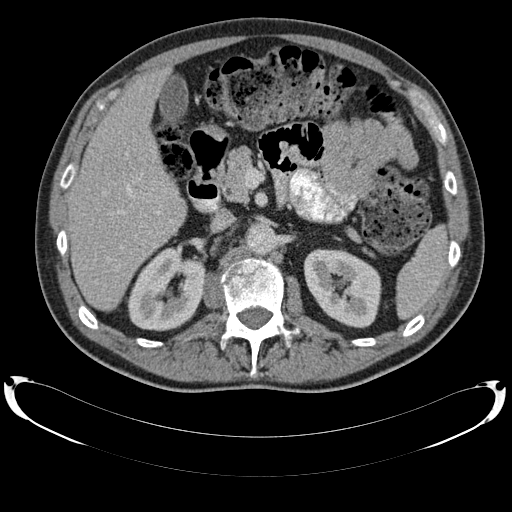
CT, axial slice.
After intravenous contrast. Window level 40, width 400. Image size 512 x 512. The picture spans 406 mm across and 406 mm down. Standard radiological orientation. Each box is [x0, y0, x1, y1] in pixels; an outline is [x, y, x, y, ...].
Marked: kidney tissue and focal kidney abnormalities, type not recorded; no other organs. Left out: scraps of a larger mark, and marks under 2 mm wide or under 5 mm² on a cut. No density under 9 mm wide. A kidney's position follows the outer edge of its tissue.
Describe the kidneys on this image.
The right renal parenchyma is at [127, 247, 207, 333]. The left renal parenchyma is at [302, 248, 383, 330].
No focal abnormality is marked in either kidney on this image.